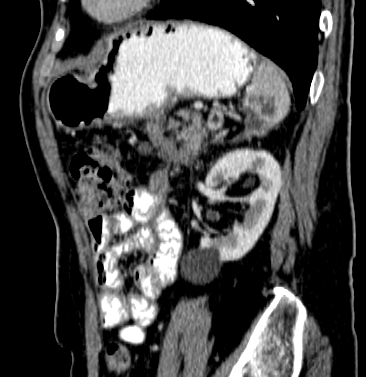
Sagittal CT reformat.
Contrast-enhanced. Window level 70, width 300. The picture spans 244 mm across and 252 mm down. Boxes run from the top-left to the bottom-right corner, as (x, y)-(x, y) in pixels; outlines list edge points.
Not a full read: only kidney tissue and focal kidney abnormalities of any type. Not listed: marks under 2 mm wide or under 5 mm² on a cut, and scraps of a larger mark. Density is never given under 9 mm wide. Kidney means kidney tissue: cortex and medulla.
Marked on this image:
Left kidney tissue: outline (245, 148) (250, 148) (252, 150) (262, 150) (269, 153) (272, 156) (272, 158) (276, 160) (280, 166) (280, 191) (274, 204) (274, 209) (270, 217) (270, 220) (268, 224) (265, 226) (265, 229) (258, 240) (255, 242) (252, 249) (240, 258) (234, 261) (226, 261) (223, 263) (221, 261) (220, 251) (217, 247) (212, 245) (210, 247) (197, 249) (198, 242) (203, 238) (215, 238) (217, 236) (223, 236) (236, 222) (242, 222) (244, 219) (244, 212) (247, 208) (246, 200) (254, 190) (254, 189) (247, 180) (235, 180) (233, 182) (226, 182) (221, 186) (216, 187) (206, 186) (206, 177) (217, 160) (224, 159) (227, 155) (238, 150) (243, 150).
The left kidney has an abnormality of 31 x 26 mm, anterior lower pole, at (179, 244)-(224, 286); average density 10 HU, near water density, hypodense to the adjacent parenchyma (110 HU).